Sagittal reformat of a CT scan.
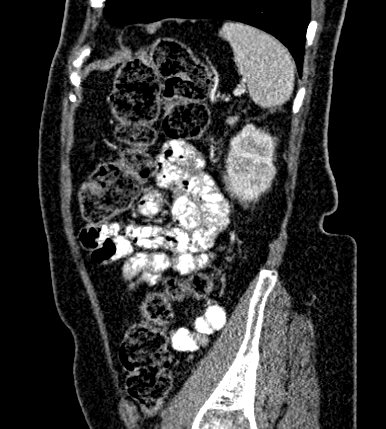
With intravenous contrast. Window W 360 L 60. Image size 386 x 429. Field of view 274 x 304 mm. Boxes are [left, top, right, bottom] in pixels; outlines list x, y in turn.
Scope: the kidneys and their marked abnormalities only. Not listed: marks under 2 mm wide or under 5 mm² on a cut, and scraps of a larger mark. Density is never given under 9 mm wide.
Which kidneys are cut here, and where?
Left kidney [222, 122, 277, 205].
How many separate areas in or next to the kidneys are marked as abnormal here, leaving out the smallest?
None.
No focal abnormality is marked in the left kidney on this image.